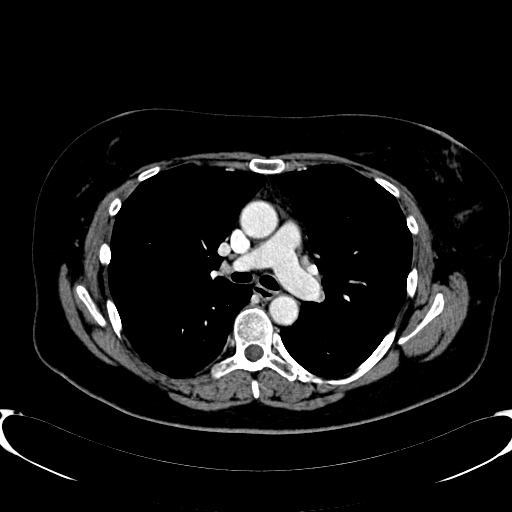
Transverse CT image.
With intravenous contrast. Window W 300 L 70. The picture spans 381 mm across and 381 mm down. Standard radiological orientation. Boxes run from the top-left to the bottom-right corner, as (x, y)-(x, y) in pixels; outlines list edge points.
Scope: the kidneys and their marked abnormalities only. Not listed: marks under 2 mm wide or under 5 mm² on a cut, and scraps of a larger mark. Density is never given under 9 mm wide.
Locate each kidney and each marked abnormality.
This slice is roughly 17 cm above the level of the kidneys and shows no kidney.